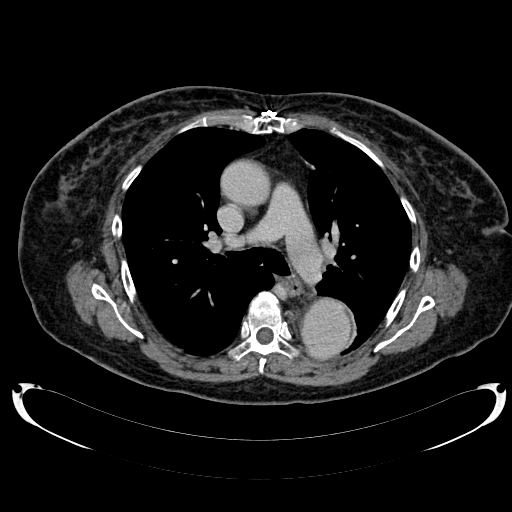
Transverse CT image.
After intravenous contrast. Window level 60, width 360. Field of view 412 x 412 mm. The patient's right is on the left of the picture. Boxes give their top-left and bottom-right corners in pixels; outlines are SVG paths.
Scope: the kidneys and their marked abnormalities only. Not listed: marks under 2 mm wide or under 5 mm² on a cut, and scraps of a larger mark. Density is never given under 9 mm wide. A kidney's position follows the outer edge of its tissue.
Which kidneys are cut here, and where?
The slice lies above the level of the kidneys, by about 16 cm; no kidney tissue is cut.
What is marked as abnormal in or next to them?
None.